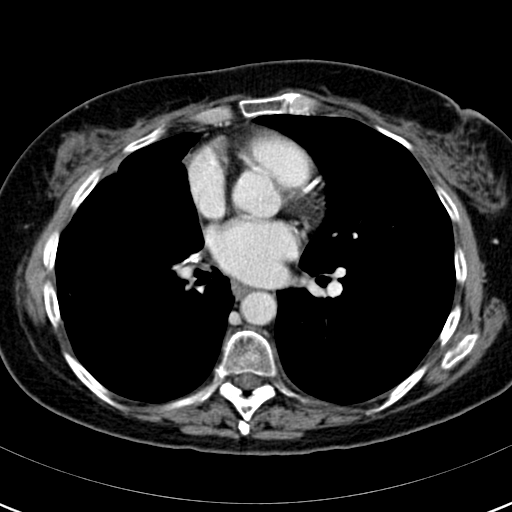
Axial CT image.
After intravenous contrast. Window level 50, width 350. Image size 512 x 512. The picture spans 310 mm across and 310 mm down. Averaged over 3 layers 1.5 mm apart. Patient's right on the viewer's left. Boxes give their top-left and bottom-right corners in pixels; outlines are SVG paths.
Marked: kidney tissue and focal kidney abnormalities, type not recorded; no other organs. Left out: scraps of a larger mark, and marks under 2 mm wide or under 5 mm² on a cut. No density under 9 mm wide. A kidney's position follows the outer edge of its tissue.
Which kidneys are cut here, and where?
No kidney is on this slice, which lies roughly 11 cm above the level of the kidneys.
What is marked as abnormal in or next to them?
None.